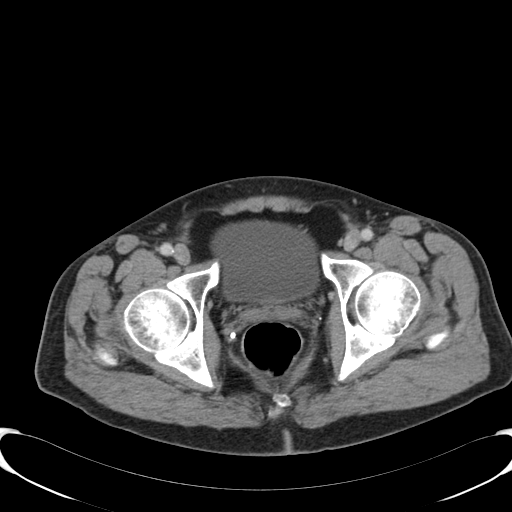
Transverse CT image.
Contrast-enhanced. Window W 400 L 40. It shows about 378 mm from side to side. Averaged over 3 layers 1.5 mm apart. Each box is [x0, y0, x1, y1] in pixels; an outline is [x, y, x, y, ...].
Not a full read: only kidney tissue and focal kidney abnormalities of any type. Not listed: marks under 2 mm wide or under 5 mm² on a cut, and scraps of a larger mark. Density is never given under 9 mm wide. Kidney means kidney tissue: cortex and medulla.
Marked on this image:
No kidney is on this slice, which lies roughly 15 cm below the level of the kidney.